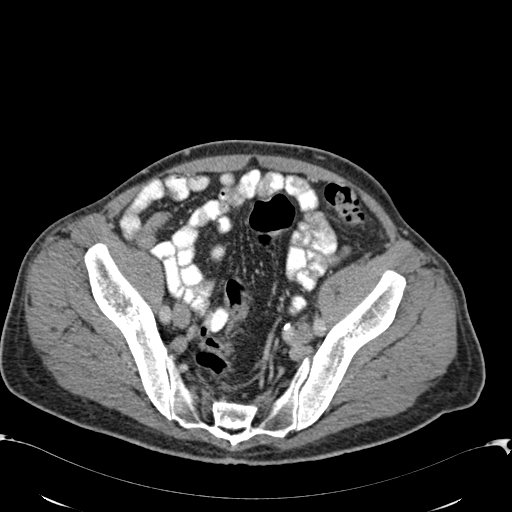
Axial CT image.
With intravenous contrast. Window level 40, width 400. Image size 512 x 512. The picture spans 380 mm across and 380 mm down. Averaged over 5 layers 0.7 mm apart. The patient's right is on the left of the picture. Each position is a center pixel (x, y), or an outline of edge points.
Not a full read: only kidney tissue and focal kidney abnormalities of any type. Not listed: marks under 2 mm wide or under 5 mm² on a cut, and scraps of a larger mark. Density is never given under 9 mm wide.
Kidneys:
This slice is about 4 cm below the level of the kidneys and shows no kidney.